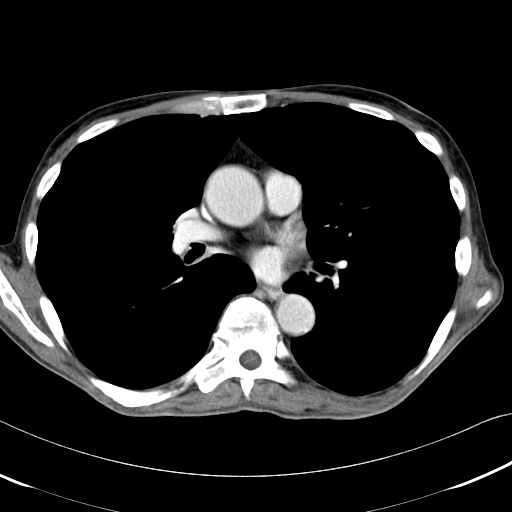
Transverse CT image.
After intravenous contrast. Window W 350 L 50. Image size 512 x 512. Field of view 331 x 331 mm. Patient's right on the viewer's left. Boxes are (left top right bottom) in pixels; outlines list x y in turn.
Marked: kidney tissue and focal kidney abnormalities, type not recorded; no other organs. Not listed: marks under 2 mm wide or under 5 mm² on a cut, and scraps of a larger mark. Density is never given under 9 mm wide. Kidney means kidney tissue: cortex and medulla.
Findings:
No kidney is on this slice, which lies about 10 cm above the level of the kidneys.